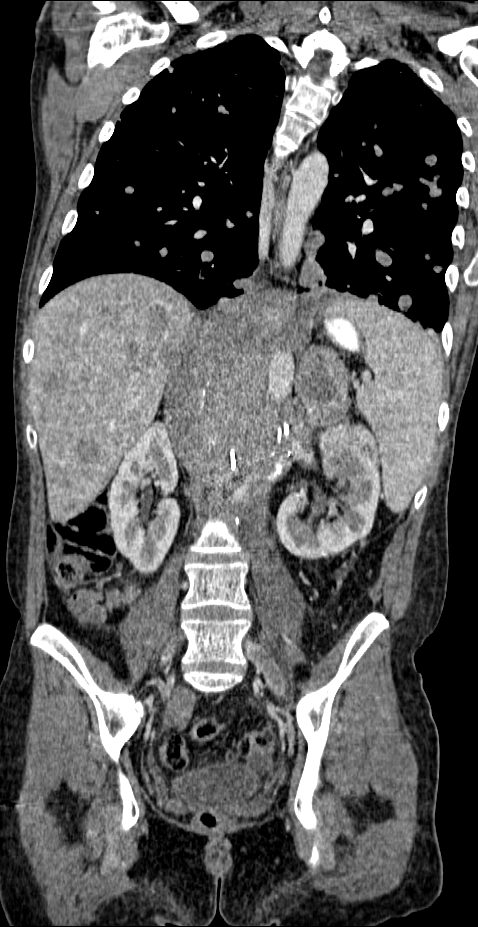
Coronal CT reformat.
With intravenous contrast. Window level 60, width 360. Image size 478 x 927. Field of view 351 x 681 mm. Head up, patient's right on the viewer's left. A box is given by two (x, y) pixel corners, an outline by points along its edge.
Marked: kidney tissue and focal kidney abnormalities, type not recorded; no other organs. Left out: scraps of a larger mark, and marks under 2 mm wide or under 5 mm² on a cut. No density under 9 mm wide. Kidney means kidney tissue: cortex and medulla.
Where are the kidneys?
Right kidney tissue: (107, 421)-(182, 574). Left kidney (275, 425)-(382, 562).
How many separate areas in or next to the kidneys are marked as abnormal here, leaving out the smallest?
None.
No abnormality is recorded in either kidney on this cut.